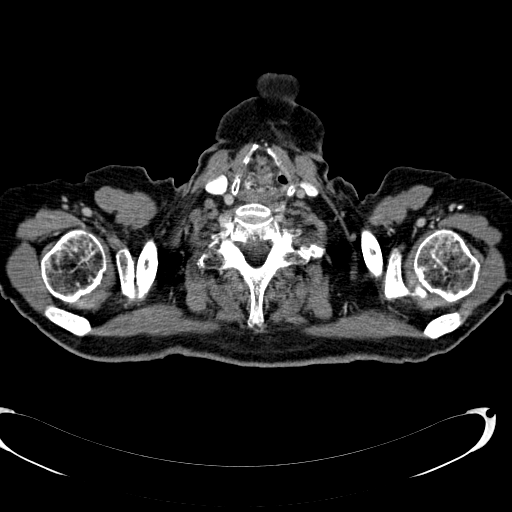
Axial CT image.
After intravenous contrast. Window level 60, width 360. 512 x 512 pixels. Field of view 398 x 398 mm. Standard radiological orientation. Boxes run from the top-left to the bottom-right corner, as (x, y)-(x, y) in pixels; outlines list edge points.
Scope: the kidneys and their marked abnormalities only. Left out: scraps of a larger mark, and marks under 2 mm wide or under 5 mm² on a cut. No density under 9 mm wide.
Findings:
This slice is roughly 27 cm above the level of the kidneys and shows no kidney.